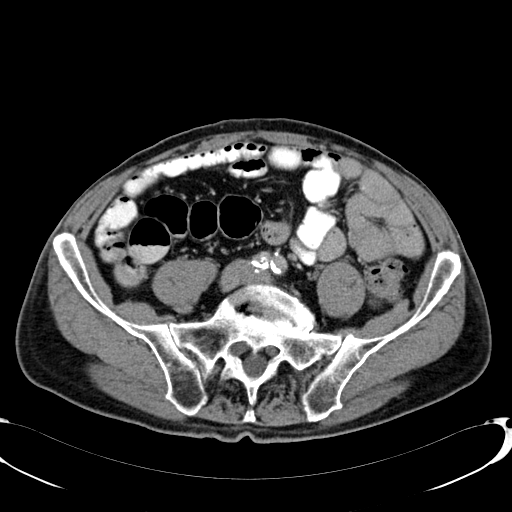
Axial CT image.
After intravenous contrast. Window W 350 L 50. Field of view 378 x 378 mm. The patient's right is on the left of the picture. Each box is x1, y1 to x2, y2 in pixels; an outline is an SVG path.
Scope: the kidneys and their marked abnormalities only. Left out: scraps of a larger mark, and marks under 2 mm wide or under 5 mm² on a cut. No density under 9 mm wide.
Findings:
The slice lies below the level of the kidneys, by roughly 3 cm; no kidney tissue is cut.